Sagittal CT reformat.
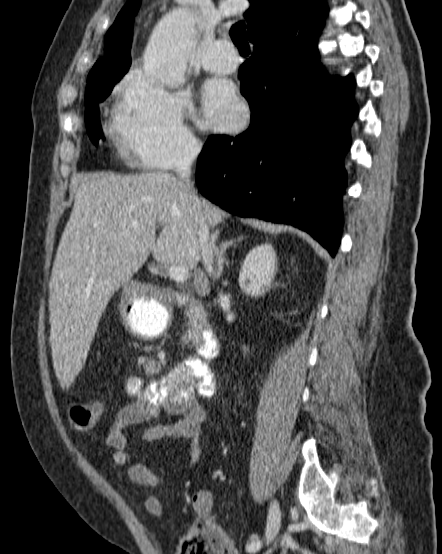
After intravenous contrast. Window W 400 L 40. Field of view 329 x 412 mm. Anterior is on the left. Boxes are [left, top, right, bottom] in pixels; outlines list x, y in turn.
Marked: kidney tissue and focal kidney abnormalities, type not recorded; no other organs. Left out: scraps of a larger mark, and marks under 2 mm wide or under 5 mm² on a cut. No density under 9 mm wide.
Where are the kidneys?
Right kidney tissue: outline [264, 244, 272, 248, 275, 254, 276, 264, 274, 282, 272, 284, 271, 290, 265, 296, 262, 296, 260, 298, 252, 298, 250, 296, 247, 296, 240, 288, 240, 272, 243, 267, 244, 260, 249, 252, 253, 248, 257, 248].
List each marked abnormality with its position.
Right renal lesion, at [243, 279, 253, 285].